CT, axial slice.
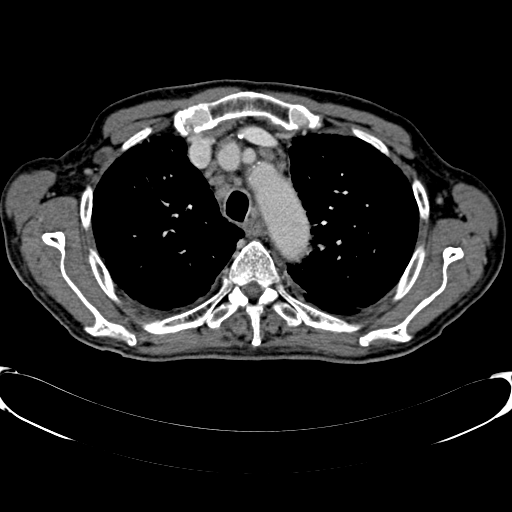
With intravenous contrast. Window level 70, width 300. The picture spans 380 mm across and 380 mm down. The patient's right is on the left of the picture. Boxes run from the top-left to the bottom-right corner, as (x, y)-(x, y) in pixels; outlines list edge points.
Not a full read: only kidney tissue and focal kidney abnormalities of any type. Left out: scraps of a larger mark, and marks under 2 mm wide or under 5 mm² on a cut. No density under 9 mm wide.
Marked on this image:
The slice lies above the level of the kidneys, by about 21 cm; no kidney tissue is cut.